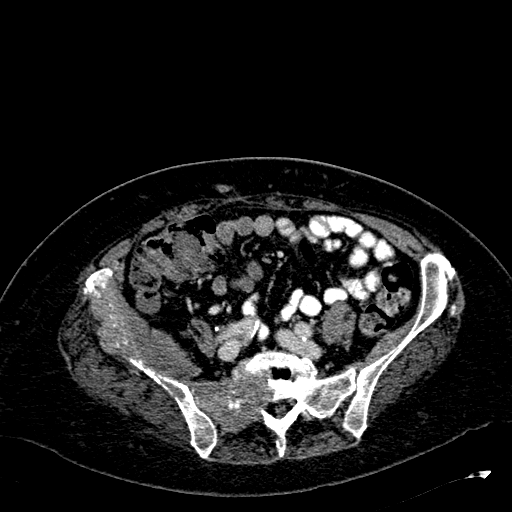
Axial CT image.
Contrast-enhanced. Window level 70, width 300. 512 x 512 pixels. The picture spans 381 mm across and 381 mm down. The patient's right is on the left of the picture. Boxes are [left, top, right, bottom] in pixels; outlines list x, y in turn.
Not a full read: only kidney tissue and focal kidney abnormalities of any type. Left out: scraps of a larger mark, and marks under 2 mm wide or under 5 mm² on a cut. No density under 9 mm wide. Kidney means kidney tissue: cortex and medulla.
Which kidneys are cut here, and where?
No kidney is on this slice, which lies about 4 cm below the level of the kidneys.
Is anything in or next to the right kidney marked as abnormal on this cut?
No.
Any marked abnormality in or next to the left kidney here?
No.